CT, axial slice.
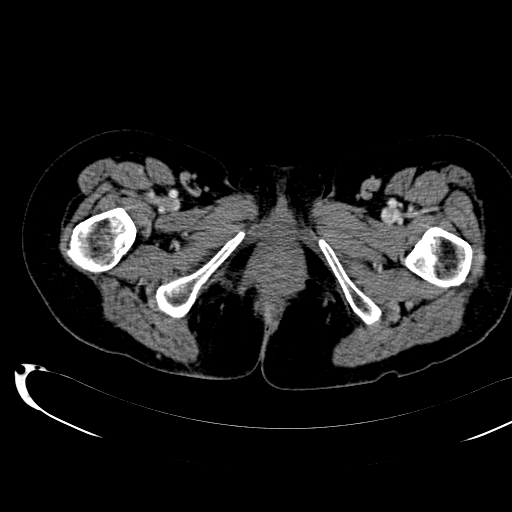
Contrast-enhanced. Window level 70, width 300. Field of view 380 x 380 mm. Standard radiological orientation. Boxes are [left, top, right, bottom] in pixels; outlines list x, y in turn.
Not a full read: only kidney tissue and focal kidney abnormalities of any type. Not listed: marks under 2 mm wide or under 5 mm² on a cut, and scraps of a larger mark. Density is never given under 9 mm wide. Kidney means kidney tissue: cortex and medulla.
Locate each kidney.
The slice lies below the level of the kidneys, by roughly 25 cm; no kidney tissue is cut.
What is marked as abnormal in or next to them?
None.